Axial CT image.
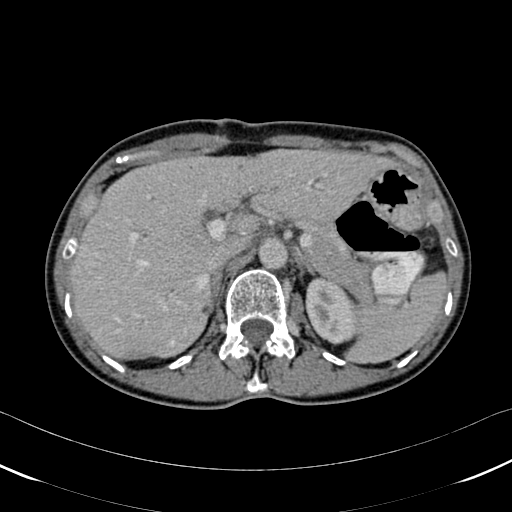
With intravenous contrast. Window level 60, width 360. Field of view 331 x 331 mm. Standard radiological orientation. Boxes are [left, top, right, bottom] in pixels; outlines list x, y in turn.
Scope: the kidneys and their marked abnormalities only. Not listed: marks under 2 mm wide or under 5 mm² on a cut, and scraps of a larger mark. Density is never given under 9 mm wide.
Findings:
No right kidney on this image. The left renal parenchyma is at [304, 278, 358, 345], cut through its upper third.
No focal abnormality is marked in the left kidney on this image.